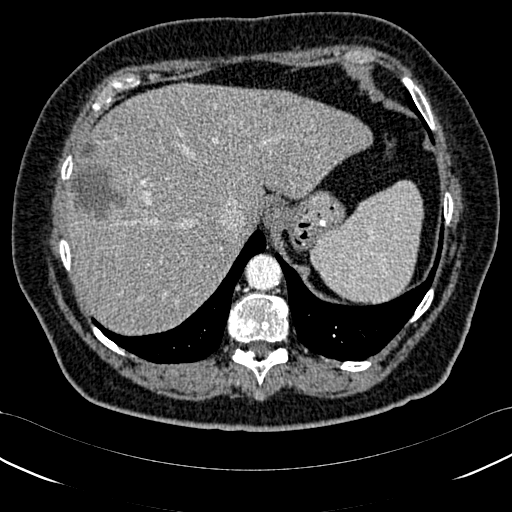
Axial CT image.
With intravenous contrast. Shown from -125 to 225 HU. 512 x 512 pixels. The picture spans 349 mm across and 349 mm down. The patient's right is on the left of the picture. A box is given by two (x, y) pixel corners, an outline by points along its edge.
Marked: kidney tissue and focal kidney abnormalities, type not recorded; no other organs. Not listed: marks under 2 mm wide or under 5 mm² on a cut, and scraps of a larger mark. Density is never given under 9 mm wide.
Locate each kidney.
The slice lies above the level of the kidneys, by less than 3 cm; no kidney tissue is cut.
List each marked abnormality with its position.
None.